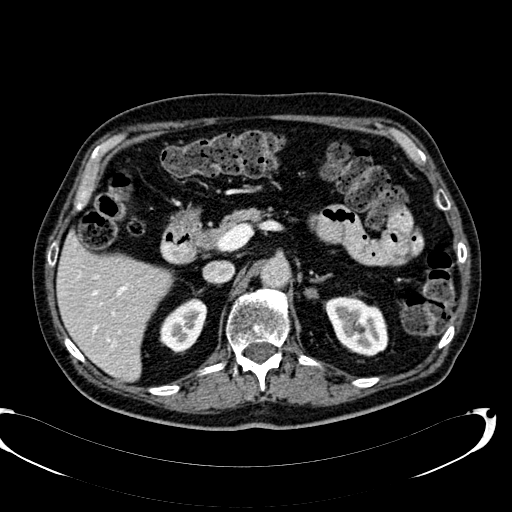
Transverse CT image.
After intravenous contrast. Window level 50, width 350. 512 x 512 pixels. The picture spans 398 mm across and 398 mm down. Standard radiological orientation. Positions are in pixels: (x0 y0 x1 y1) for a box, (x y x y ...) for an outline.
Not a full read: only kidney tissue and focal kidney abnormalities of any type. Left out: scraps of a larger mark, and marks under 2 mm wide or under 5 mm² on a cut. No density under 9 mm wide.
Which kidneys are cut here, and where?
Right kidney tissue: (158 298 208 354), cut through its upper third. The left renal parenchyma is at (323 295 390 358); the slice crosses its upper third.
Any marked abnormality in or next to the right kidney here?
No. No focal abnormality is marked in the right kidney on this image.
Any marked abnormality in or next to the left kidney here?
No. The left kidney shows no marked lesion here.